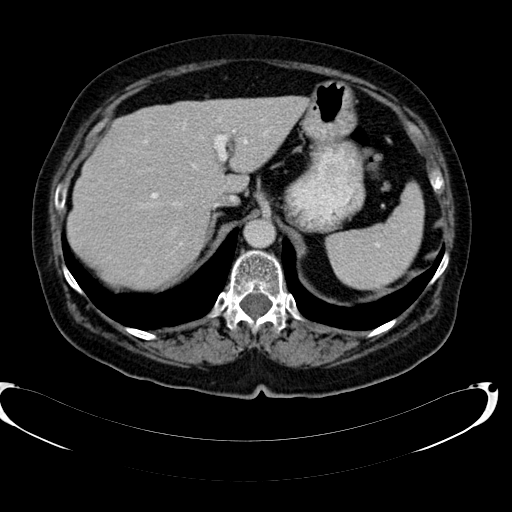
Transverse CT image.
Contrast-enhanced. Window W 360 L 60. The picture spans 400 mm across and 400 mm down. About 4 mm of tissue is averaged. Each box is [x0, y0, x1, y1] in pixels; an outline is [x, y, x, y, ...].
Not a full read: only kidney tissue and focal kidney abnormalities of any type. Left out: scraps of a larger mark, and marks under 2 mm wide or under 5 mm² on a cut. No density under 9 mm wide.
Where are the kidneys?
This slice is less than 3 cm above the level of the kidneys and shows no kidney.
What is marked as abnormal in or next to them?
None.